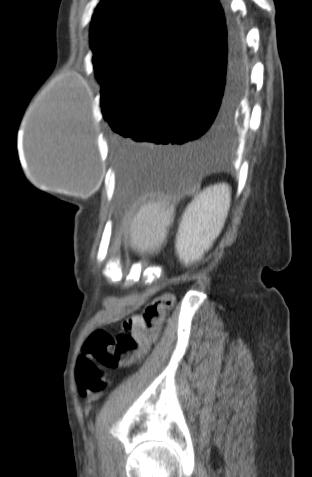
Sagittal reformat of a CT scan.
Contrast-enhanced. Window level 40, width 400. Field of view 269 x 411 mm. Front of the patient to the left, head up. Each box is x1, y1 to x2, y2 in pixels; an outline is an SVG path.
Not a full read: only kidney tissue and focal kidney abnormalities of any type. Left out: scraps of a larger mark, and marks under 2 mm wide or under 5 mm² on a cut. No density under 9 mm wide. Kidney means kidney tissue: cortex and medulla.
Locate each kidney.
Left kidney tissue: outline M220 183H226L232 192L229 211L223 228L214 241L211 248L204 255L203 259L196 264L187 266L179 261L175 252V237L179 229V223L183 213L186 207L202 189Z.
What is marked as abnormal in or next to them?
The left kidney shows no marked lesion here.